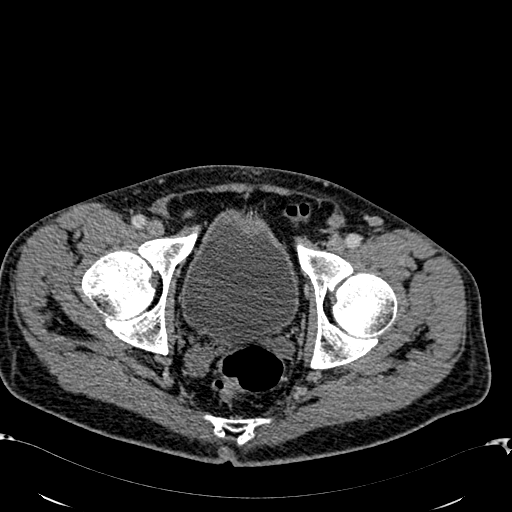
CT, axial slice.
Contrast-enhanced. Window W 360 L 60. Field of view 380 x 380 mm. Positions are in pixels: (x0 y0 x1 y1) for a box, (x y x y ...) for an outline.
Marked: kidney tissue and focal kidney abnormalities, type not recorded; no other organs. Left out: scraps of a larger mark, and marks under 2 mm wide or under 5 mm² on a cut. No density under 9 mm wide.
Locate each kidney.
No kidney is on this slice, which lies about 9 cm below the level of the kidneys.
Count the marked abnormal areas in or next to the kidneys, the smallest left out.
None.